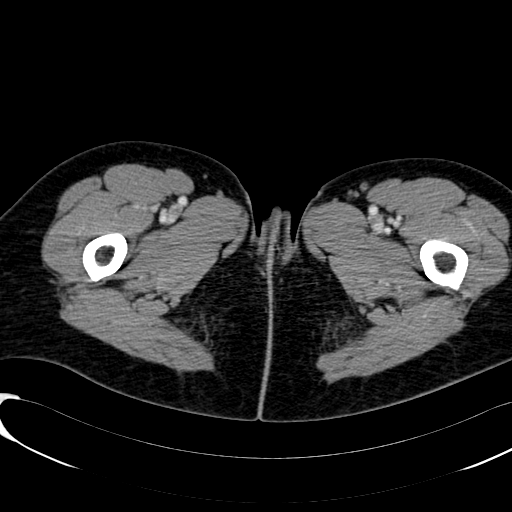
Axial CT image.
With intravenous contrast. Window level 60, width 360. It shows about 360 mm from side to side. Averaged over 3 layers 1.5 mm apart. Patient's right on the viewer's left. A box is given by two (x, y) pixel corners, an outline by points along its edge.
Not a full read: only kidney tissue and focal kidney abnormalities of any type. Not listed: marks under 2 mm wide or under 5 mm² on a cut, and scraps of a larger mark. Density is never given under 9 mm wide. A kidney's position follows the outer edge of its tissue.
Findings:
This slice is roughly 24 cm below the level of the kidneys and shows no kidney.